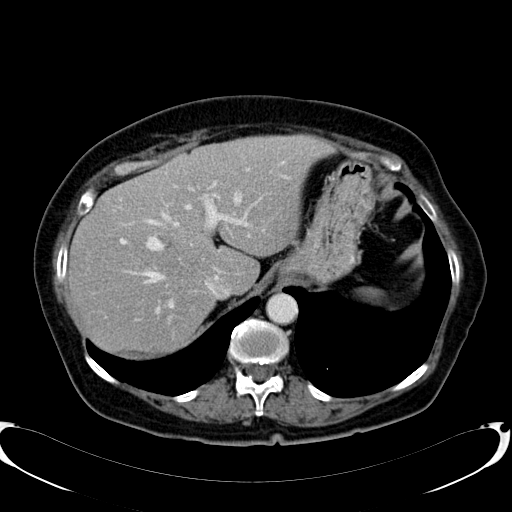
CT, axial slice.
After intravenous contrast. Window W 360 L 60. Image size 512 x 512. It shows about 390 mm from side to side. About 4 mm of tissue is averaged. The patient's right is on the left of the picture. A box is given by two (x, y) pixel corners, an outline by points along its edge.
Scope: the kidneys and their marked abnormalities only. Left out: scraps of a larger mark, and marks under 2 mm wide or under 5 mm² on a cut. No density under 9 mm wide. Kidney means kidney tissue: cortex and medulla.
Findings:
No kidney is on this slice, which lies less than 3 cm above the level of the kidney.